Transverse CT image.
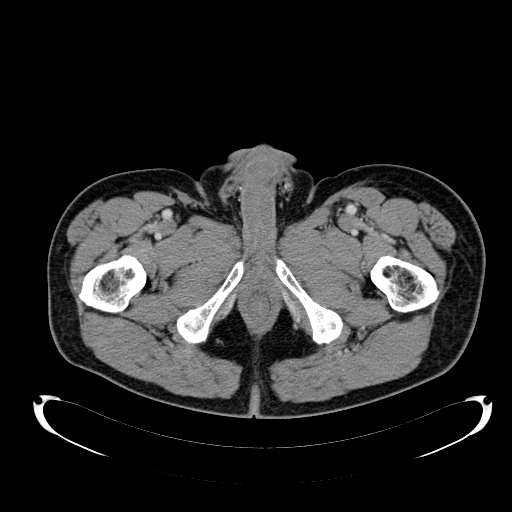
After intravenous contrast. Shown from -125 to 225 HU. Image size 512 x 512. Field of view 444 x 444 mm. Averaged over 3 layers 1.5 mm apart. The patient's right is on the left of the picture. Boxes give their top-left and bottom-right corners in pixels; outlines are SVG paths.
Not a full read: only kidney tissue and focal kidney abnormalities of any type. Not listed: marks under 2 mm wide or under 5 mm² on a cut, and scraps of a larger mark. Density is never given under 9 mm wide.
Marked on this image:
No kidney is on this slice, which lies roughly 22 cm below the level of the kidneys.